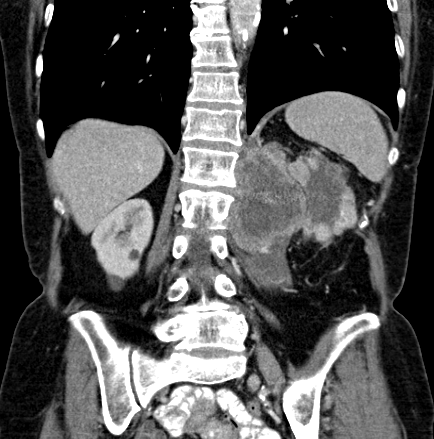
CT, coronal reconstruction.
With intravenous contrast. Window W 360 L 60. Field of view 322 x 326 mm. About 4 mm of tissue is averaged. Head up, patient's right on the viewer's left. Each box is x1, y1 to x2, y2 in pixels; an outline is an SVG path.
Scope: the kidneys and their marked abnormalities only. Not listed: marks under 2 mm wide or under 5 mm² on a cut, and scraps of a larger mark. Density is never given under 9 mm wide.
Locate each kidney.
Right kidney tissue: outline M134 198L146 199L151 207L153 218L152 231L148 244L143 254L140 255L136 250H133L130 253L129 257L132 260L139 261L137 269L131 276L127 278H121L116 275H109L105 270L98 260L97 253L92 244V237L95 228L103 218L126 201Z. The left kidney is not seen on this cut.
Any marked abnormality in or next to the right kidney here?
Yes. 12 mm abnormality of the right kidney, at x1=107 y1=273 x2=125 y2=291; attenuation near 20 HU, near water density. Abnormality of the right kidney, medial part, 8 mm, at x1=128 y1=249 x2=141 y2=261.
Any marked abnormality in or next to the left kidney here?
No.